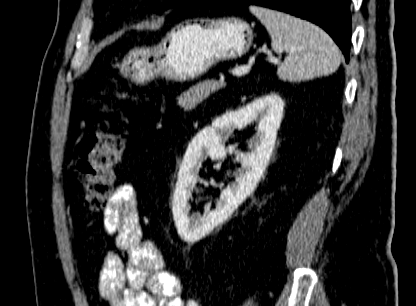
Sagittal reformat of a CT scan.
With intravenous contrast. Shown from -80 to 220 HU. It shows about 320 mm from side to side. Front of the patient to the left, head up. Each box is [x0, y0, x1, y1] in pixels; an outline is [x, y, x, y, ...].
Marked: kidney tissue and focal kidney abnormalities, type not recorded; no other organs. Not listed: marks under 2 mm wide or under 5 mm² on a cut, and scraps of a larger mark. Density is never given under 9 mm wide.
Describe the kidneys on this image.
Left kidney tissue: [170, 92, 287, 244].
The left kidney shows no marked abnormality here.